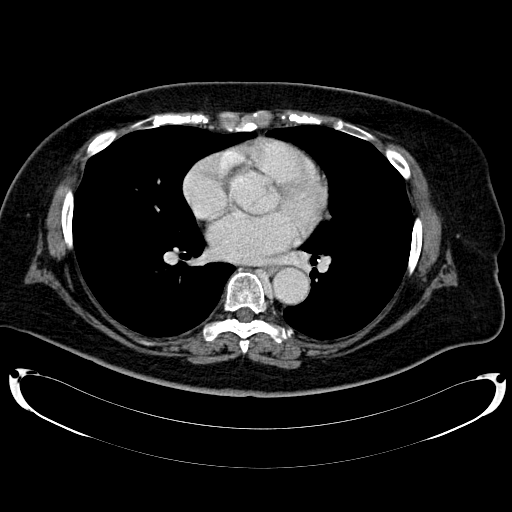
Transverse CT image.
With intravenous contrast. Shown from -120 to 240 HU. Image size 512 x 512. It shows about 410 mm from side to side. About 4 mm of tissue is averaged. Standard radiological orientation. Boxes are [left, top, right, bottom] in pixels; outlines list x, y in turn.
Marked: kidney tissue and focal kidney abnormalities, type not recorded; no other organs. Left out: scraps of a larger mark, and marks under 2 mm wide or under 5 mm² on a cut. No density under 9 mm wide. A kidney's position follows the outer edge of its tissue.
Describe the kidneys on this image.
No kidney is on this slice, which lies about 17 cm above the level of the kidney.